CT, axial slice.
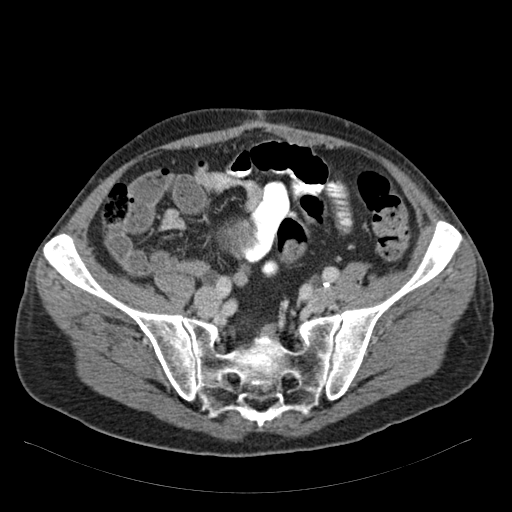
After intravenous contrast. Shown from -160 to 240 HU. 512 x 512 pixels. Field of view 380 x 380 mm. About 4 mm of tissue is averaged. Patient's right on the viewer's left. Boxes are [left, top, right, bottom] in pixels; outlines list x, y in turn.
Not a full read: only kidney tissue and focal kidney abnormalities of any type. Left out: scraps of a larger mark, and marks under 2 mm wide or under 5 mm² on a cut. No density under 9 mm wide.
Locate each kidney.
The slice lies below the level of the kidneys, by roughly 7 cm; no kidney tissue is cut.
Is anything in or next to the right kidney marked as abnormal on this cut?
No.
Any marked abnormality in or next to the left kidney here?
No.